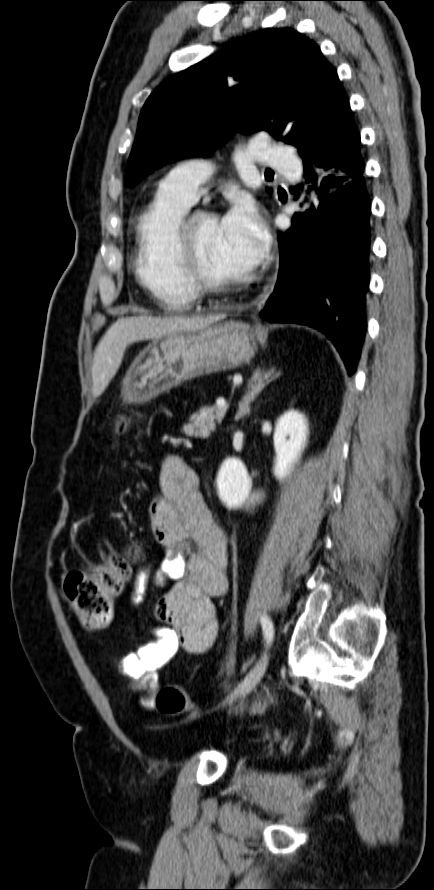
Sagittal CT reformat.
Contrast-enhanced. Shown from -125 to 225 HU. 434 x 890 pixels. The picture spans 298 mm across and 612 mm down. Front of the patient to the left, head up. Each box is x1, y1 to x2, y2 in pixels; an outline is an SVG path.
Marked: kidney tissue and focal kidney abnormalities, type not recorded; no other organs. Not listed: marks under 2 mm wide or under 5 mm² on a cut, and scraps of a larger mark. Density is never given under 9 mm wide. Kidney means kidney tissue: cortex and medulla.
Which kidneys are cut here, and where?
Left kidney tissue: in two parts, outline M227 457H238L243 461L252 482L250 488V502L248 506L245 508L228 507L219 493L217 480L222 467L223 460Z and outline M291 410H299L303 413L306 421L308 440L301 459L291 470L290 473L285 478H277L274 473V459L276 452L273 440L277 423L285 413Z.
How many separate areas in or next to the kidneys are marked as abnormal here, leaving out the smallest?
One.
- Focal abnormality of the left kidney, at x1=284 y1=433 x2=291 y2=441; smaller than 5 mm in this plane.